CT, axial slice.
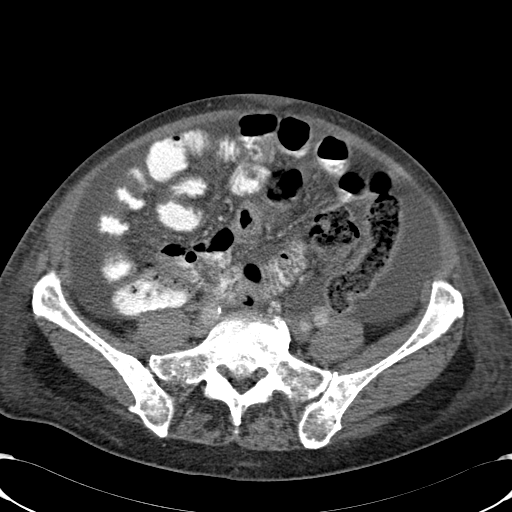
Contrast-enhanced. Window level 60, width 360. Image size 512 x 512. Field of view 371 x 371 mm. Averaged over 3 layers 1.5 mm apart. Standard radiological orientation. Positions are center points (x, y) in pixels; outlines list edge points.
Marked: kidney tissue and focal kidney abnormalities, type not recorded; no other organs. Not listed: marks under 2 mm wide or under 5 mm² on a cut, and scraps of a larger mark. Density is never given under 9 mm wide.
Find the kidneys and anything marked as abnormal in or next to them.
This slice is roughly 5 cm below the level of the kidneys and shows no kidney.